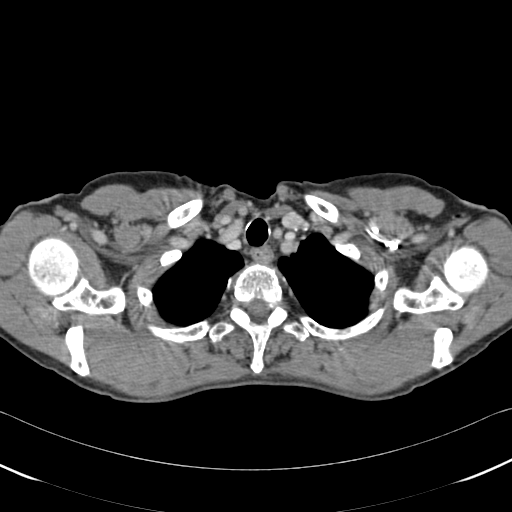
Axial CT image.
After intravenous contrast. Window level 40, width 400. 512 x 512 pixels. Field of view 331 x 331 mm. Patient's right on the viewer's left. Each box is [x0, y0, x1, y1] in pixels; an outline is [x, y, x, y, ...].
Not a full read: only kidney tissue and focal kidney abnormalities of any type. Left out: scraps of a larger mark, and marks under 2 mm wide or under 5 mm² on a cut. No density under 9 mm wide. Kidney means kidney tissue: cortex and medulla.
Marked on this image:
No kidney is on this slice, which lies about 23 cm above the level of the kidneys.